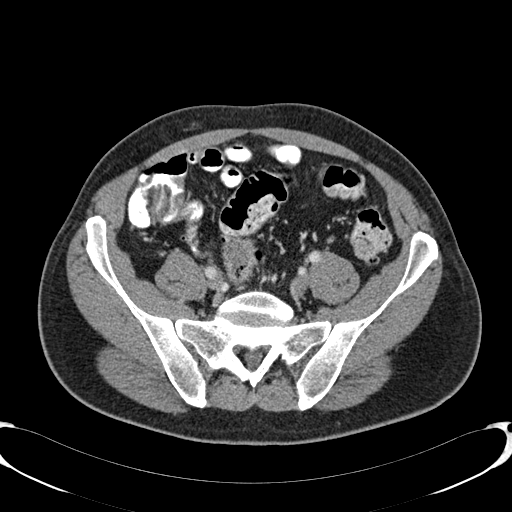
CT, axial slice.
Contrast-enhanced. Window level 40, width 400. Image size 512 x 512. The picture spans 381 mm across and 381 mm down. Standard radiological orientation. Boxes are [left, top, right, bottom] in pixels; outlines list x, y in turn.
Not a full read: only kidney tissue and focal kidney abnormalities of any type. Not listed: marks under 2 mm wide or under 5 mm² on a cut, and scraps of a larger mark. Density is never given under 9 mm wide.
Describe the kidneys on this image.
The slice lies below the level of the kidneys, by about 10 cm; no kidney tissue is cut.